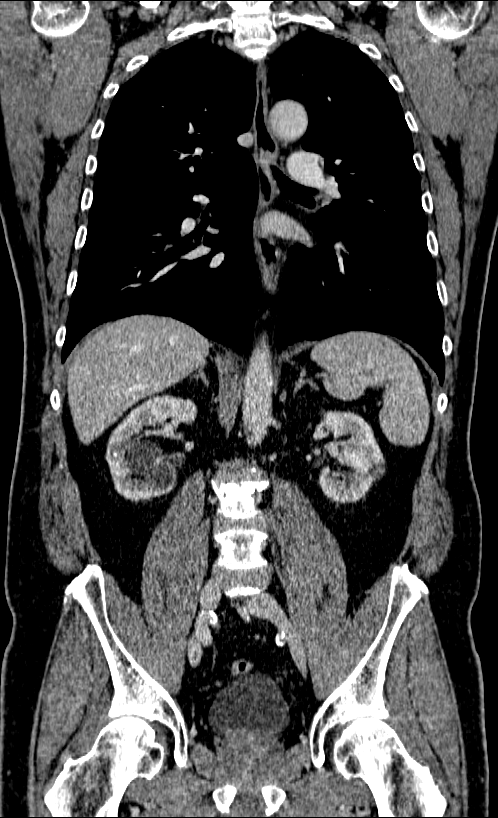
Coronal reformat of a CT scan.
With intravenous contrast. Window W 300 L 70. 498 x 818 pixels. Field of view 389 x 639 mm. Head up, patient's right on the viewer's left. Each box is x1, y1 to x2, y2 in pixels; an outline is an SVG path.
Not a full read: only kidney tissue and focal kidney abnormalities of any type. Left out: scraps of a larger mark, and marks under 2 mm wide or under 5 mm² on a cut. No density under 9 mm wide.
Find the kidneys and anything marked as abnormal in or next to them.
Right kidney tissue: outline M159 396L191 399L193 406L196 410V418L193 419L189 424H185L178 419L170 417L165 422L161 424H153L151 426H148L135 435L136 443L126 452L124 458V459L131 465L130 468L132 472L129 474V476L131 478H144L143 482L153 488H161L163 486H167L175 477L176 482L173 488L161 495H154L152 497L142 499L140 501H133L122 495L114 486L108 462L106 460L107 447L114 430L129 414L130 411L138 407L148 399Z. Left kidney tissue: outline M327 411H349L359 417H362L375 436L378 446L381 449V452L386 461V467L380 461H378L369 468L368 473L370 477L376 478L374 484L368 491V493L360 501L349 503L348 505H340L339 503L332 501L327 497L320 485V476L325 472L329 471L335 476H339L346 472L350 465V452L348 449L352 437L347 434L345 436H341L337 438L332 434L327 424Z.
[{"finding": "lesion", "kidney": "right", "size": "43 mm", "density": "average density 10 HU, lower than the kidney tissue beside it (about 70 HU)", "location": "outline M136 442H156L158 448L163 452L157 459L158 461L156 463L158 465H166L171 470L174 476L172 482L168 486H164L162 488H152L150 486H147L143 483L145 477L144 473L141 470H131V466L124 460V457L126 451Z"},
{"finding": "lesion", "kidney": "left", "site": "lateral interpolar region", "size": "15 mm", "density": "about 35 HU inside, darker than the nearby kidney tissue (about 110 HU)", "location": "x1=367 y1=460 x2=387 y2=479"}]